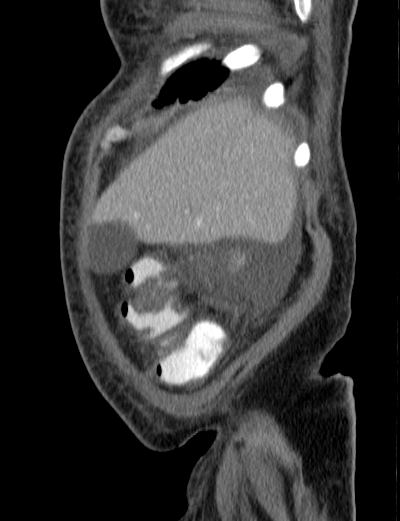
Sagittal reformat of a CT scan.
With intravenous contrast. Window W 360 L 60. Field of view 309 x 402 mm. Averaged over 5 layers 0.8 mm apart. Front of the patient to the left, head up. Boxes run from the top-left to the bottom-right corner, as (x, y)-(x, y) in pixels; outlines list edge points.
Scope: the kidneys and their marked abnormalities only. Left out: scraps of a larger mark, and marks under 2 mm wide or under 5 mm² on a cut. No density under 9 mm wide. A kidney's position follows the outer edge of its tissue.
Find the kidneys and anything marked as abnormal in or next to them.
Right kidney tissue: (212, 253)-(239, 265).
- Right renal lesion, at (225, 257)-(243, 267); seen only at its margin on this cut.